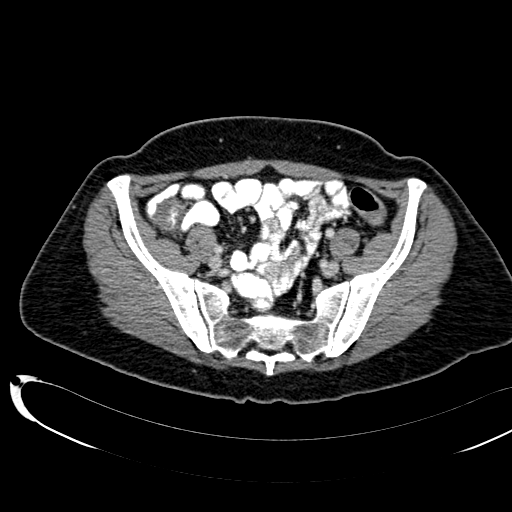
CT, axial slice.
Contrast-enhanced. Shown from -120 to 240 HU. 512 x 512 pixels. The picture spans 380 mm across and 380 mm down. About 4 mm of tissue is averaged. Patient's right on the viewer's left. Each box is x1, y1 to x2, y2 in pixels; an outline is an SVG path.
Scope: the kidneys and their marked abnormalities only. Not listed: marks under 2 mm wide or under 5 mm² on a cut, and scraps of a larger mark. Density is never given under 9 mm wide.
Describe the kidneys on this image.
The slice lies below the level of the kidneys, by about 9 cm; no kidney tissue is cut.